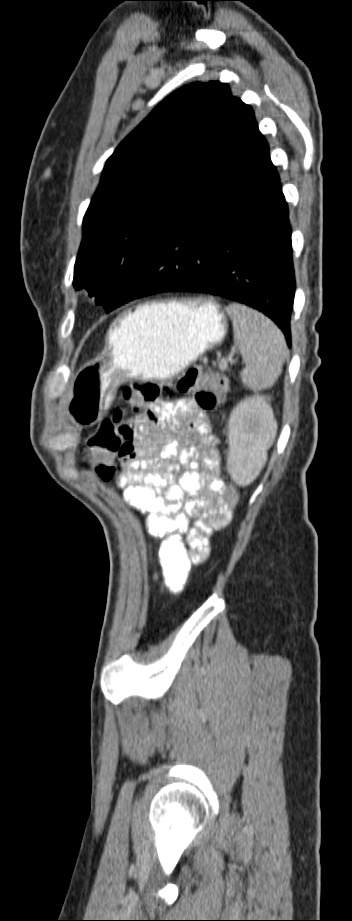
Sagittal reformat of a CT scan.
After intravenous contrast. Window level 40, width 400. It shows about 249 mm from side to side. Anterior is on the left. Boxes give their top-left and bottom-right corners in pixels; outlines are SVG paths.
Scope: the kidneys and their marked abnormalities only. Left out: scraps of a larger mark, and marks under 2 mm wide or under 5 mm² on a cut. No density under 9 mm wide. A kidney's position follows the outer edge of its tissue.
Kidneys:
Left kidney tissue: outline M252 395H270L271 411L274 418V423L276 425L275 439L266 451L268 460L265 465L260 468L258 475L248 486H239L229 477V474L226 469V458L228 455V444L226 437L228 432L229 418L233 408L238 405L242 399L245 397H250Z.
No lesion is recorded in the left kidney on this cut.